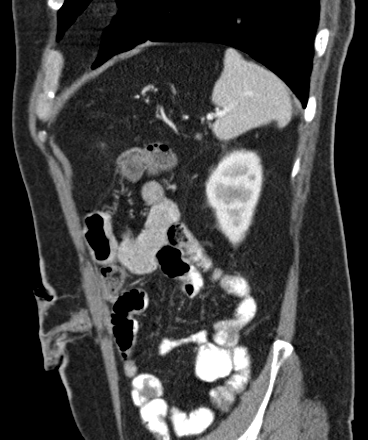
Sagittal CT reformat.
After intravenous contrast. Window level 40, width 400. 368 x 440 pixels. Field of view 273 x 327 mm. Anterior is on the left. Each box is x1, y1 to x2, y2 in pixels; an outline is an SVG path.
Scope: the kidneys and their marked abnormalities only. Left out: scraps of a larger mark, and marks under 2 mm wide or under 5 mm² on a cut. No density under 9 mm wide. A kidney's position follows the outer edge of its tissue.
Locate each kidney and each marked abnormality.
Left kidney x1=203 y1=148 x2=265 y2=246.
The left kidney shows no marked lesion here.